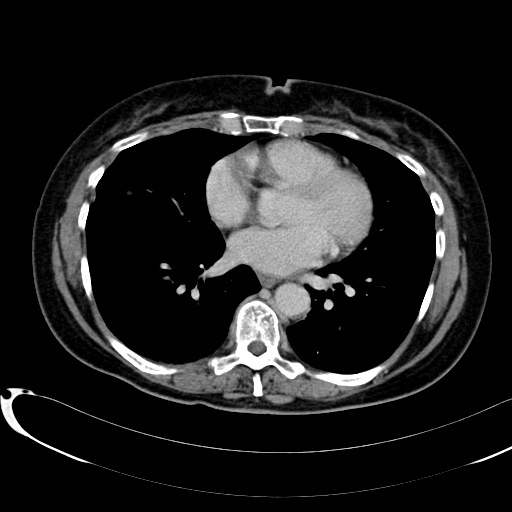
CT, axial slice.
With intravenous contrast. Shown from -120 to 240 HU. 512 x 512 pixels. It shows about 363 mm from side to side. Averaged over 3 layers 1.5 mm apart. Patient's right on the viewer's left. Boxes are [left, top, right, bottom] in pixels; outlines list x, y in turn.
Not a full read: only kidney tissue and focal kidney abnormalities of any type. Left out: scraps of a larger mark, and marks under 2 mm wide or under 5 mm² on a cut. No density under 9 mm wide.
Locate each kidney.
This slice is roughly 10 cm above the level of the kidneys and shows no kidney.
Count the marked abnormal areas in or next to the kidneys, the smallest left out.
None.